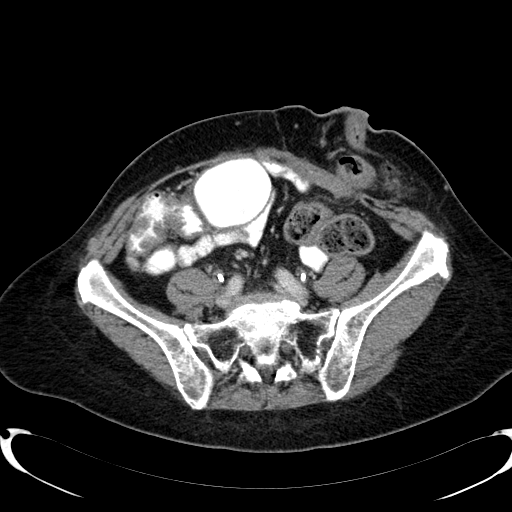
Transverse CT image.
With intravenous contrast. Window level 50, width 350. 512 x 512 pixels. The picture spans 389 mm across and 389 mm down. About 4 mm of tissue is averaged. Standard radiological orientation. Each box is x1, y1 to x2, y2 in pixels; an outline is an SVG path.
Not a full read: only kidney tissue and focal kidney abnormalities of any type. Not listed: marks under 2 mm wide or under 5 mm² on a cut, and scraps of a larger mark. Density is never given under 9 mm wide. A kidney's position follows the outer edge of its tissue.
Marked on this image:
The slice lies below the level of the kidneys, by roughly 8 cm; no kidney tissue is cut.